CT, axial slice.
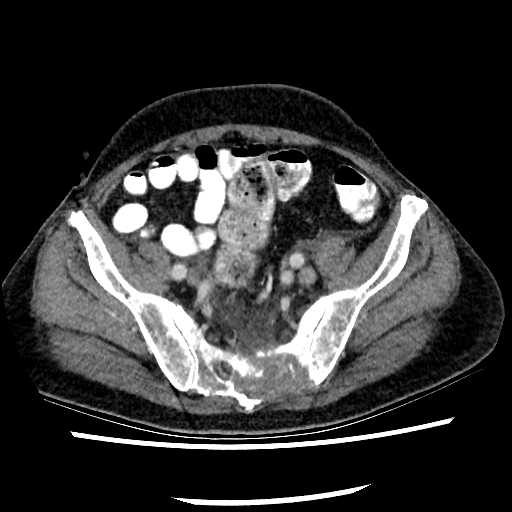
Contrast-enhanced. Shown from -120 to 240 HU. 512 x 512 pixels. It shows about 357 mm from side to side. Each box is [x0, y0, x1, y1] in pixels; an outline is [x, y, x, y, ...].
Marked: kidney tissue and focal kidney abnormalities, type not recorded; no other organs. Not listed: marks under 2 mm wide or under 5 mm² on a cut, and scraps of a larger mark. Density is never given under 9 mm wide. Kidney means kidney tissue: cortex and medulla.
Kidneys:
No kidney is on this slice, which lies about 5 cm below the level of the kidneys.